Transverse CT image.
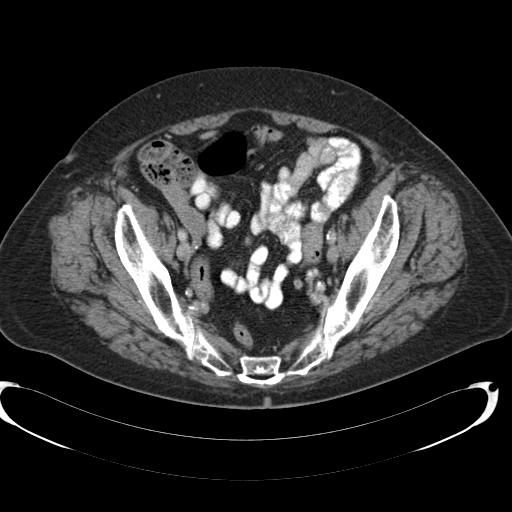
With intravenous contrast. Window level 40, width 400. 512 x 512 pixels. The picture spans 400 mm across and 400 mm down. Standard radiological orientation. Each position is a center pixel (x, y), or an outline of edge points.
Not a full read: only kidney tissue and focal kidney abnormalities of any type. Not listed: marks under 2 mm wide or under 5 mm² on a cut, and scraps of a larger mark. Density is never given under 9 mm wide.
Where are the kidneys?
The slice lies below the level of the kidneys, by about 8 cm; no kidney tissue is cut.
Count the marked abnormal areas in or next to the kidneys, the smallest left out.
None.